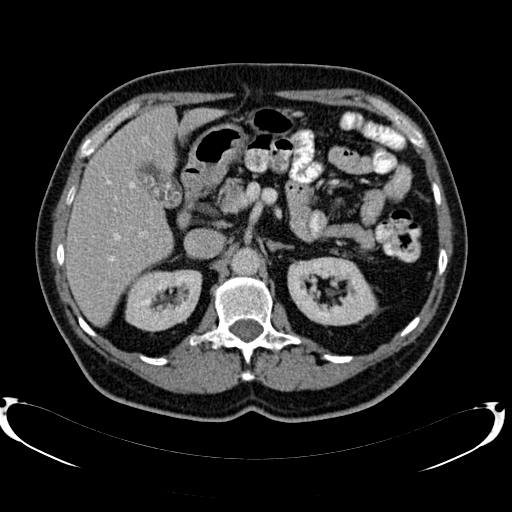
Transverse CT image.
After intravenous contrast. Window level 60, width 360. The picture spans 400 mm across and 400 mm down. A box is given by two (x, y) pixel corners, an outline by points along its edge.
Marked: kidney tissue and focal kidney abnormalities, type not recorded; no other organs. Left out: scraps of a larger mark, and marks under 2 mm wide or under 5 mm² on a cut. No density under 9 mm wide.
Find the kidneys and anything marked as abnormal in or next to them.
Right kidney (124, 269)-(204, 334), cut through its upper third. The left renal parenchyma is at (286, 255)-(376, 327).
No abnormality is recorded in either kidney on this cut.